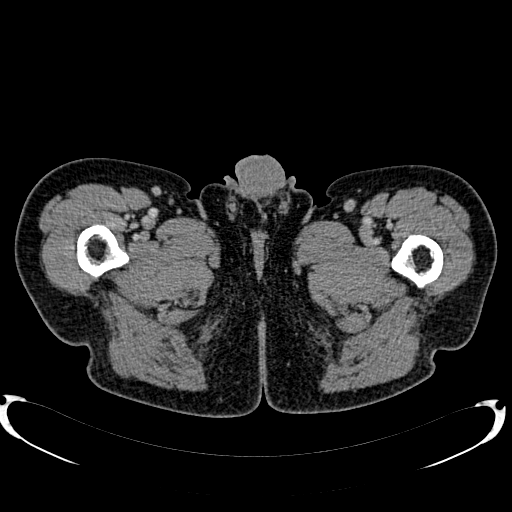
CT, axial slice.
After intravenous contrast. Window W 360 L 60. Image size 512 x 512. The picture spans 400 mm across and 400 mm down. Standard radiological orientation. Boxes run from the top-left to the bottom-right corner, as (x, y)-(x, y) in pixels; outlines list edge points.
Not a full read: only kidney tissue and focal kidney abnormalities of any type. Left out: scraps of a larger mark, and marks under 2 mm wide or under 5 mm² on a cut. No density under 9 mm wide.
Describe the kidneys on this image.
The slice lies below the level of the kidneys, by roughly 25 cm; no kidney tissue is cut.